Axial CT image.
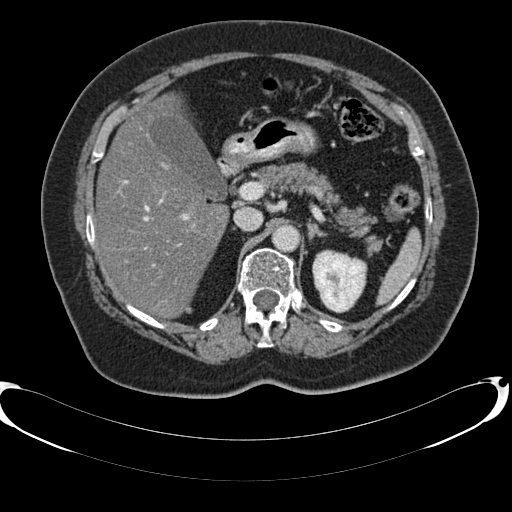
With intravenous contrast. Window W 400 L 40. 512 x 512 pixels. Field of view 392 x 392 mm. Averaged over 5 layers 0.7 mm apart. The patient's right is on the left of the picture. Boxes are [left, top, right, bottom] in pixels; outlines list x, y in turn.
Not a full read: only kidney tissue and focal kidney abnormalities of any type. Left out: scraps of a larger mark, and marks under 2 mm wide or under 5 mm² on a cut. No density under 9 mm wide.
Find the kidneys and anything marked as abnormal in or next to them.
The right kidney ends at about this level. Left kidney [311, 249, 368, 315], at the level of its upper third.
No lesion is recorded in the left kidney on this cut.